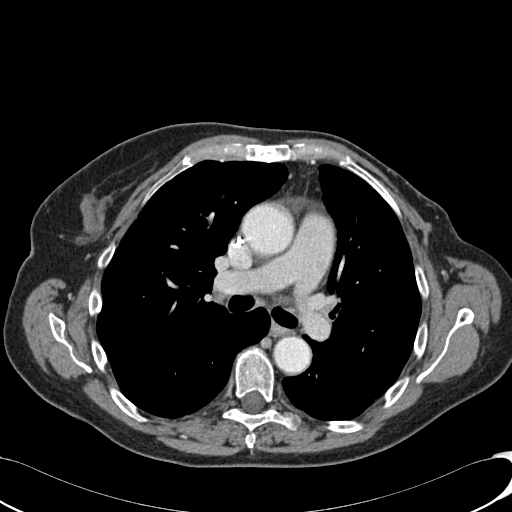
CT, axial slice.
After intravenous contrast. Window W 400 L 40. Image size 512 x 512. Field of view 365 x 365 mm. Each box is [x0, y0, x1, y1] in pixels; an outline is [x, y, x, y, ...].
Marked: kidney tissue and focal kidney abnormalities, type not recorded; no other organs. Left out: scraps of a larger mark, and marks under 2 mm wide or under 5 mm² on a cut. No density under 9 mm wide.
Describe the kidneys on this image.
The slice lies above the level of the kidneys, by about 13 cm; no kidney tissue is cut.